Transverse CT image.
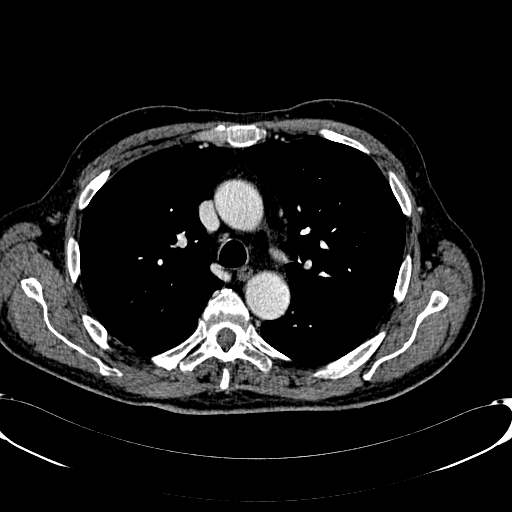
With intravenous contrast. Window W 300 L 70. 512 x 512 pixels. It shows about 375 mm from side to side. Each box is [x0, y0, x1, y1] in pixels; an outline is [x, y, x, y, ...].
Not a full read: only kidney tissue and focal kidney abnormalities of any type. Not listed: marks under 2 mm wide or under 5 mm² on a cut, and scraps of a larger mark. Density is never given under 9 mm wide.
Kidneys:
The slice lies above the level of the kidneys, by about 18 cm; no kidney tissue is cut.